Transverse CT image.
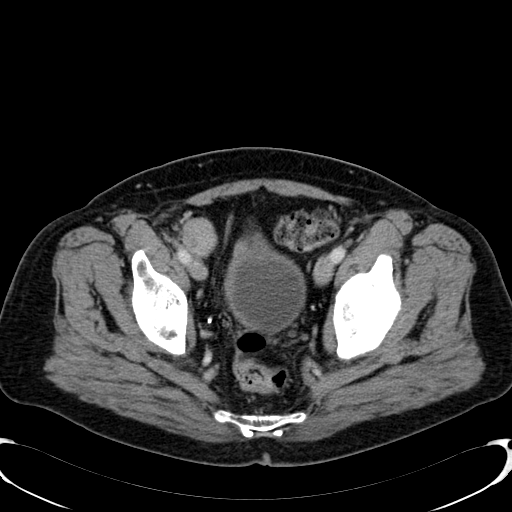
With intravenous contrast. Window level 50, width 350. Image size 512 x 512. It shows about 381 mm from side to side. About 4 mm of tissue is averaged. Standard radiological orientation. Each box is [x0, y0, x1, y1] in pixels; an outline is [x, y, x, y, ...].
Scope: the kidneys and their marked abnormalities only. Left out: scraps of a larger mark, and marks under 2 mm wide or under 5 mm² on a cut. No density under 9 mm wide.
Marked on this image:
No kidney is on this slice, which lies about 15 cm below the level of the kidneys.